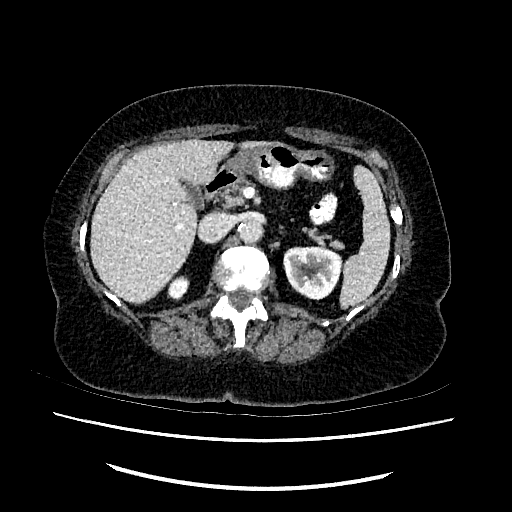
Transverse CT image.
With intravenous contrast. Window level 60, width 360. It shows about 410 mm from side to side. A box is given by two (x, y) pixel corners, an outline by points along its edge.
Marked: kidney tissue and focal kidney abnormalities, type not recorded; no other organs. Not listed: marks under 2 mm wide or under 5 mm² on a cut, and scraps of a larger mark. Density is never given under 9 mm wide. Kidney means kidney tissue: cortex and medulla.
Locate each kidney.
Right kidney tissue: outline (179, 277) (183, 277) (188, 281) (188, 289) (186, 293) (182, 295) (181, 298) (175, 299) (169, 295) (168, 288) (172, 281), at the level of its upper pole. Left kidney tissue: outline (301, 247) (324, 248) (340, 256) (341, 271) (337, 283) (330, 294) (322, 299) (313, 300) (298, 293) (292, 287) (286, 277) (284, 257) (287, 251) (291, 248), at the level of its upper pole.
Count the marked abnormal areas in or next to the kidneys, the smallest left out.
None.
No abnormality is recorded in either kidney on this cut.